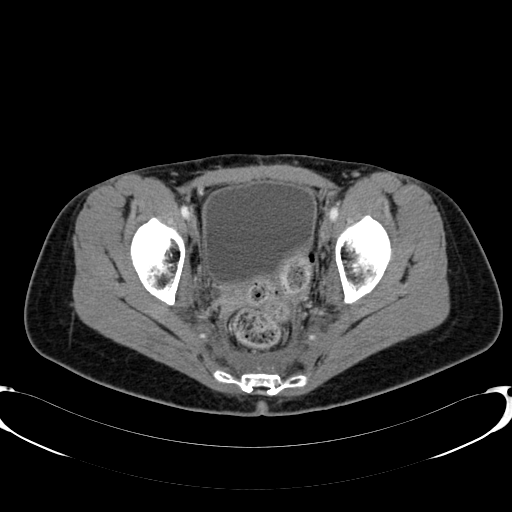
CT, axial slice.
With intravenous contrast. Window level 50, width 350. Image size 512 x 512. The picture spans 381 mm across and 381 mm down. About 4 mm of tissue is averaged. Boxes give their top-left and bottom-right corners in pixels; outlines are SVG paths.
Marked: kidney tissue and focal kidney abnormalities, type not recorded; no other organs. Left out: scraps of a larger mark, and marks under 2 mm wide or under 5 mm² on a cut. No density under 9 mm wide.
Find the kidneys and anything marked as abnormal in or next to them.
The slice lies below the level of the kidneys, by roughly 13 cm; no kidney tissue is cut.